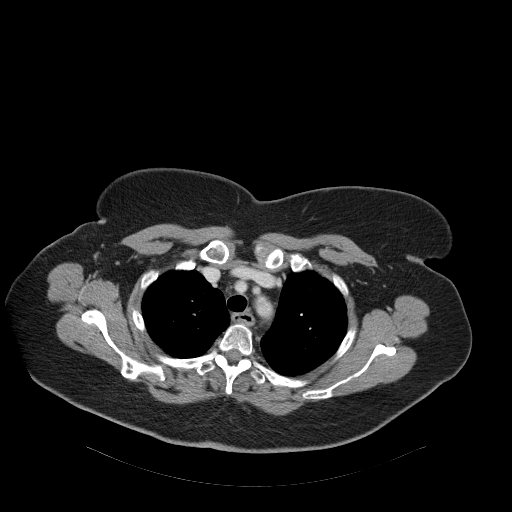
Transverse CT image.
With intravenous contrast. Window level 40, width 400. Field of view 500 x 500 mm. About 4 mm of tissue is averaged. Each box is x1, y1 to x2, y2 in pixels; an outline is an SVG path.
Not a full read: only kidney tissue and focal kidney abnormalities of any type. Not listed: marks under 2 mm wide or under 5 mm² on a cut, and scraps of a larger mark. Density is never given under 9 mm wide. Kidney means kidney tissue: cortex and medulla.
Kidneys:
No kidney is on this slice, which lies roughly 21 cm above the level of the kidneys.